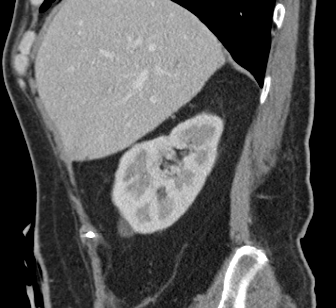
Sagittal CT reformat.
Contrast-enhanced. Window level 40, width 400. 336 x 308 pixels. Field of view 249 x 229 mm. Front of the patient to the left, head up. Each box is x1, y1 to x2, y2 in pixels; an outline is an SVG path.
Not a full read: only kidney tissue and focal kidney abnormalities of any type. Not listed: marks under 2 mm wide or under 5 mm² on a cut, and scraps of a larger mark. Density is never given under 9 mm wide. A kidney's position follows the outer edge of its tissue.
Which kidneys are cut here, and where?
Right kidney tissue: outline M200 113H210L216 115L223 121V133L218 143L216 160L205 183L202 186V189L185 213L172 225L162 231L146 234L135 233L134 229L123 218L113 201L112 191L116 180V172L119 167L122 156L133 145L151 140L160 135L169 134L178 124Z.
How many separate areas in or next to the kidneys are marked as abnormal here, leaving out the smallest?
Two.
- 16 x 13 mm abnormality of the right kidney, anterior lower pole, at x1=116 y1=217 x2=136 y2=239; attenuation near 15 HU, near water density, darker than the nearby kidney tissue (about 135 HU).
- Abnormality of the right kidney, anterior part, 7 x 4 mm, at x1=121 y1=173 x2=131 y2=182.